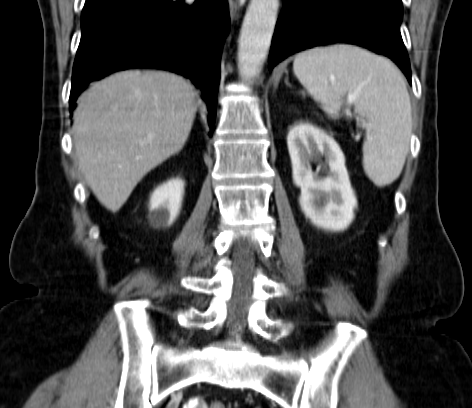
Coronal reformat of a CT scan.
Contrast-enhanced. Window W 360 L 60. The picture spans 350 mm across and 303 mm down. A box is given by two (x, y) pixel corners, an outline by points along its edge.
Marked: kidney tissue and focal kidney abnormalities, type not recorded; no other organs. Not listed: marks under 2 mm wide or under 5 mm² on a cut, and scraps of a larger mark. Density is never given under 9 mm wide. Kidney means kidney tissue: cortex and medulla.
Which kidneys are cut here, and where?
Right kidney tissue: outline (175, 179) (181, 179) (184, 182) (185, 192) (182, 201) (182, 206) (179, 211) (179, 216) (170, 225) (167, 225) (170, 217) (169, 211) (165, 207) (161, 207) (150, 212) (149, 211) (150, 202) (157, 186). The left renal parenchyma is at (285, 119)-(359, 234).
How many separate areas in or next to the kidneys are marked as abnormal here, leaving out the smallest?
Two.
- The right kidney has an abnormality of 1.8 x 1.6 cm, outline (159, 207) (167, 207) (168, 208) (170, 212) (170, 219) (169, 222) (165, 226) (154, 228) (151, 226) (149, 222) (148, 213); average density 10 HU, close to water in density, darker than the nearby kidney tissue (about 170 HU).
- Abnormality of the left kidney, at (312, 195)-(328, 210); only its edge is cut here.